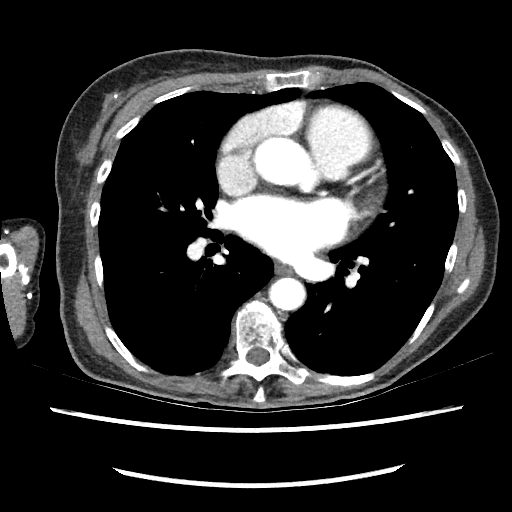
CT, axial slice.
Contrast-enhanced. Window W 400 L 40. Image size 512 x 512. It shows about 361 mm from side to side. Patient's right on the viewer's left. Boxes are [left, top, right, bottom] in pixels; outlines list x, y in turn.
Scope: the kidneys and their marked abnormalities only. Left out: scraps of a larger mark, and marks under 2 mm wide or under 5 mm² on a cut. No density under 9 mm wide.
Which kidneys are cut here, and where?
This slice is about 8 cm above the level of the kidneys and shows no kidney.
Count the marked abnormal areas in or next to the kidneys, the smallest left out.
None.